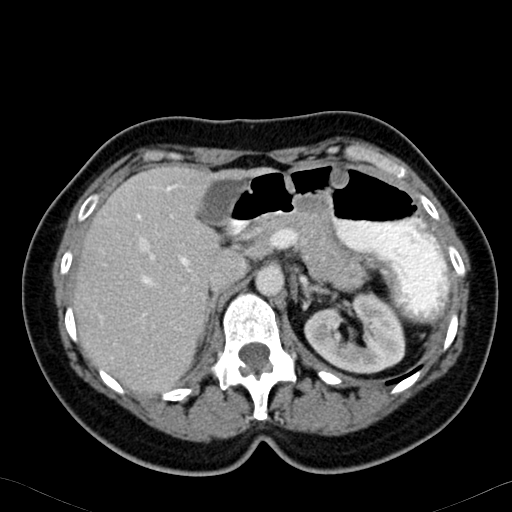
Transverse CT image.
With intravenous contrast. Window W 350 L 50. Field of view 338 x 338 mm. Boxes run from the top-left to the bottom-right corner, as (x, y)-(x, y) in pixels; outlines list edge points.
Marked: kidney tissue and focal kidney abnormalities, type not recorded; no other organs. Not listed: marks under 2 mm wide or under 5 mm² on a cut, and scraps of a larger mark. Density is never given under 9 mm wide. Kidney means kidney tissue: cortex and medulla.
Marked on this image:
This cut lies at the very end of the right kidney. Left kidney (302, 294)-(407, 375).
The left kidney shows no marked focal abnormality here.